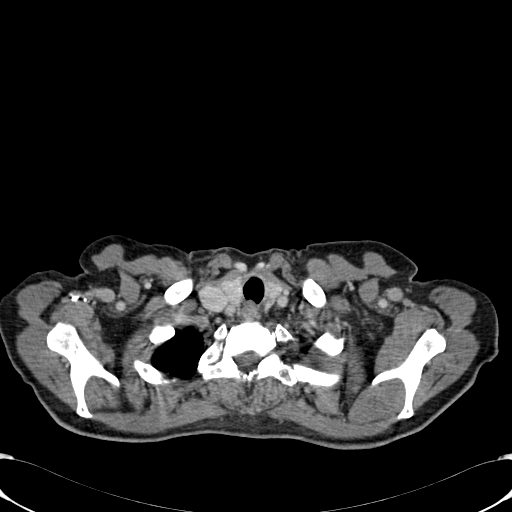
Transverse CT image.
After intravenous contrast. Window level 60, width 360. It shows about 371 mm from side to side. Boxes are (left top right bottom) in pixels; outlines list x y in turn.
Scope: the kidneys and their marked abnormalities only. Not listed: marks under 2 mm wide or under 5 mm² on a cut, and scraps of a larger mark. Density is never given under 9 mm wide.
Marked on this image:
The slice lies above the level of the kidneys, by roughly 28 cm; no kidney tissue is cut.